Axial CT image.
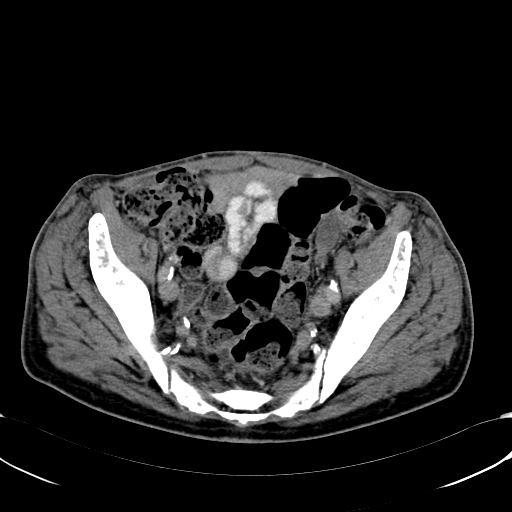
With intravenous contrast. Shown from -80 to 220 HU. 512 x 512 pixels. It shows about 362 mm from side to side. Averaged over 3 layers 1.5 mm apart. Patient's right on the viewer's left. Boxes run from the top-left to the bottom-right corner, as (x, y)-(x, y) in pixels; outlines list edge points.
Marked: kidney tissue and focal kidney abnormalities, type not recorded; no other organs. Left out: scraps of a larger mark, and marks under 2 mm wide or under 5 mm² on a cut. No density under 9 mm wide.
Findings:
This slice is about 10 cm below the level of the kidneys and shows no kidney.